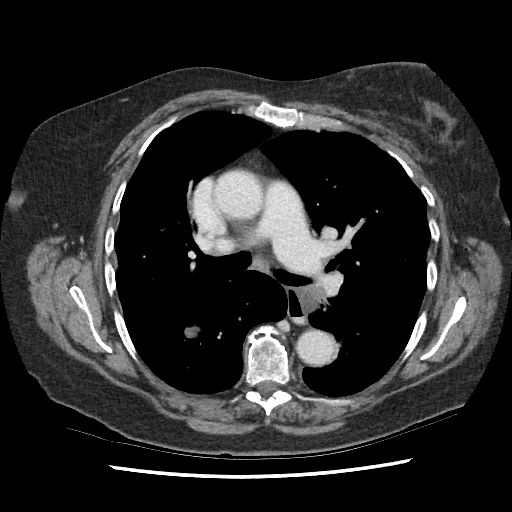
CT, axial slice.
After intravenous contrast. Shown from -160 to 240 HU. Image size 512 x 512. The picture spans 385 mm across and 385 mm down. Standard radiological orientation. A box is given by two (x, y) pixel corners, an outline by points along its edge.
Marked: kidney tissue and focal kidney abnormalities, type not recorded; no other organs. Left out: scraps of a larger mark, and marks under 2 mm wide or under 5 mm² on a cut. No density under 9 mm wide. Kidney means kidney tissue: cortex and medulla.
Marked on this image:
No kidney is on this slice, which lies about 10 cm above the level of the kidneys.